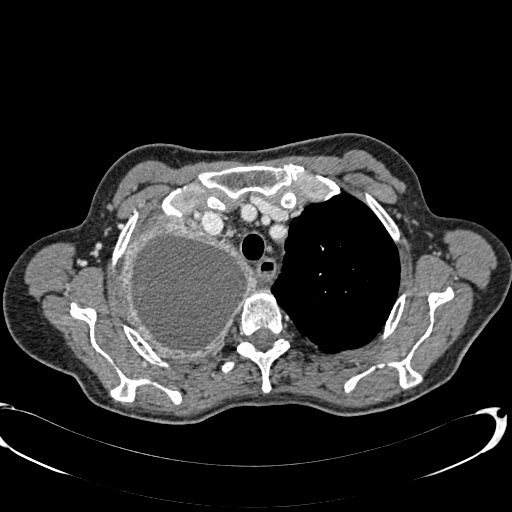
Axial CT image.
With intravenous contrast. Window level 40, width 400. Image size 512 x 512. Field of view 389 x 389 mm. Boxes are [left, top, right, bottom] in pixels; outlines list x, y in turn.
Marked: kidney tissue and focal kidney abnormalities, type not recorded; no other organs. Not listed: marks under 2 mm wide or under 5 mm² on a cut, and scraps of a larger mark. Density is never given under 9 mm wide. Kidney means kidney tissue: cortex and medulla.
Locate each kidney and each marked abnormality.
This slice is roughly 23 cm above the level of the kidney and shows no kidney.